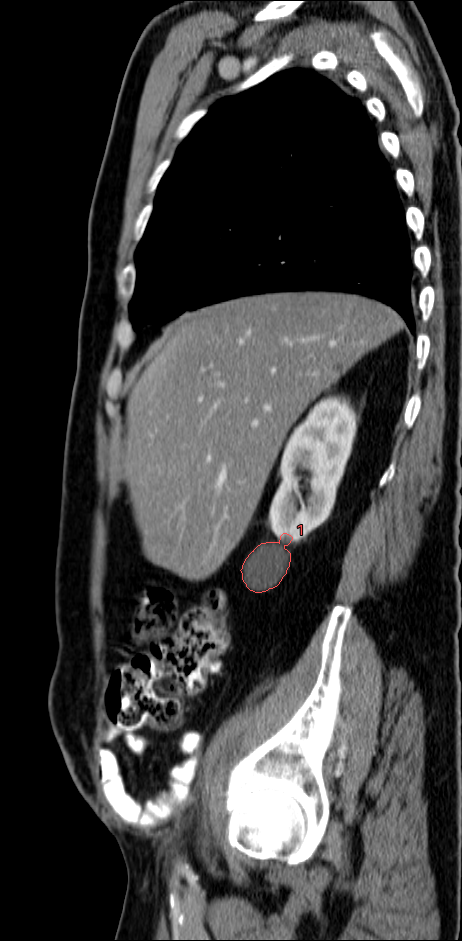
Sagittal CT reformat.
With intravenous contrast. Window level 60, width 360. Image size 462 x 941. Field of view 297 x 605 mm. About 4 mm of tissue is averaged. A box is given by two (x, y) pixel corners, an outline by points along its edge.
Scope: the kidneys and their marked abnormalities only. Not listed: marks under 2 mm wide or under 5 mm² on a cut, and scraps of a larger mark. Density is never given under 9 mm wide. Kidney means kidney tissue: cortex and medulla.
Right kidney tissue: (268, 393)-(357, 543).
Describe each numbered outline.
1. The right kidney has a focal lesion of 42 x 25 mm, lower third, attenuation near 10 HU, near water density.